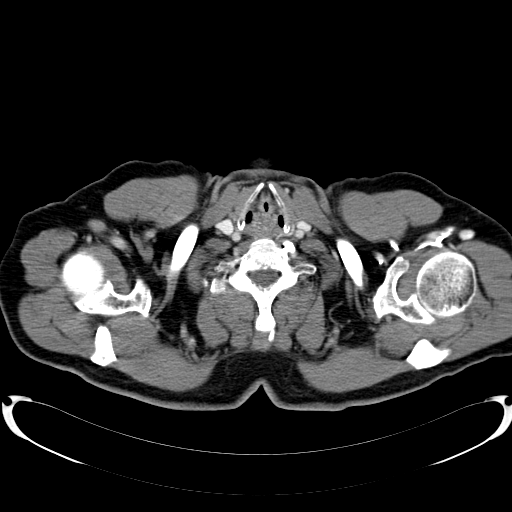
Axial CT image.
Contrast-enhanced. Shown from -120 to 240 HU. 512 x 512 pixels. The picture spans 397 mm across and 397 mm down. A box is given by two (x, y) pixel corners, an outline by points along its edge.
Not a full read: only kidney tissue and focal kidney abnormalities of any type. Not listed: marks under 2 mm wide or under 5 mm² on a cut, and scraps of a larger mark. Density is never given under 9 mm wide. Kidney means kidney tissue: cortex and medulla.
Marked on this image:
The slice lies above the level of the kidneys, by about 29 cm; no kidney tissue is cut.